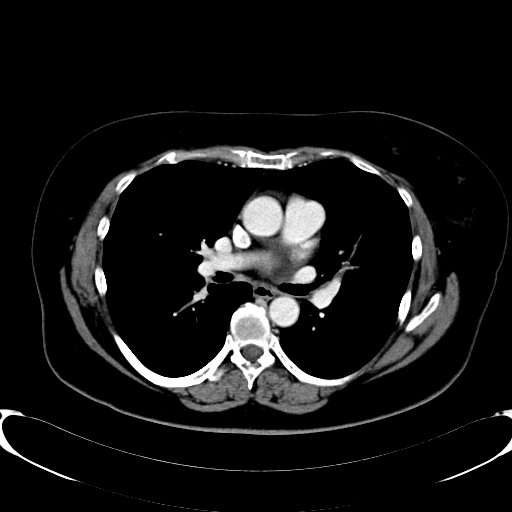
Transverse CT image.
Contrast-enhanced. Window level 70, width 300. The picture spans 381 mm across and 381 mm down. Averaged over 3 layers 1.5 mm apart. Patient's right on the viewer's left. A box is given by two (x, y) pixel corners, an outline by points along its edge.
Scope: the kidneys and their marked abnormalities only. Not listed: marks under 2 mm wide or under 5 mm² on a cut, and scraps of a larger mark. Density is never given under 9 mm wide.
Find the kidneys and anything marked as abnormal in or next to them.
The slice lies above the level of the kidneys, by roughly 15 cm; no kidney tissue is cut.